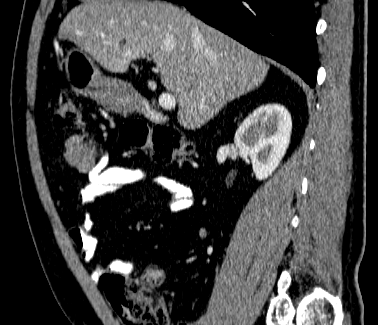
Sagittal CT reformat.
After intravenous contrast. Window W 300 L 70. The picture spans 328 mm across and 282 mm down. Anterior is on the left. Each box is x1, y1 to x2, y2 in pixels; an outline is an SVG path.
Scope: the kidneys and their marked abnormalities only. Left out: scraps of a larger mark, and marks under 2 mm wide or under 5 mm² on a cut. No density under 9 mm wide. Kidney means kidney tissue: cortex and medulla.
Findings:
The right renal parenchyma is at x1=232 y1=102 x2=294 y2=182.
The right kidney shows no marked focal abnormality here.